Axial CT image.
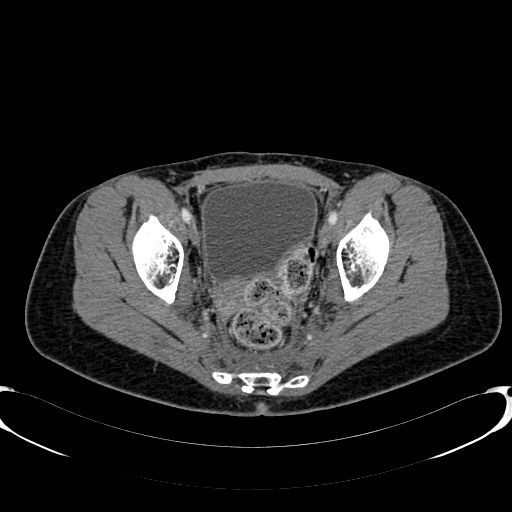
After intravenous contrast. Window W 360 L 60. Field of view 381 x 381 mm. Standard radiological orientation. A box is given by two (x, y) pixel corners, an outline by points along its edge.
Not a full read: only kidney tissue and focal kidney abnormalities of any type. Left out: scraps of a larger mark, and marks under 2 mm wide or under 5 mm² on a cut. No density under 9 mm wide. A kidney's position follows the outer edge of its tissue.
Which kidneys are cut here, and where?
No kidney is on this slice, which lies roughly 12 cm below the level of the kidneys.
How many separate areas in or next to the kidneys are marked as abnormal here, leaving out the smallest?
None.